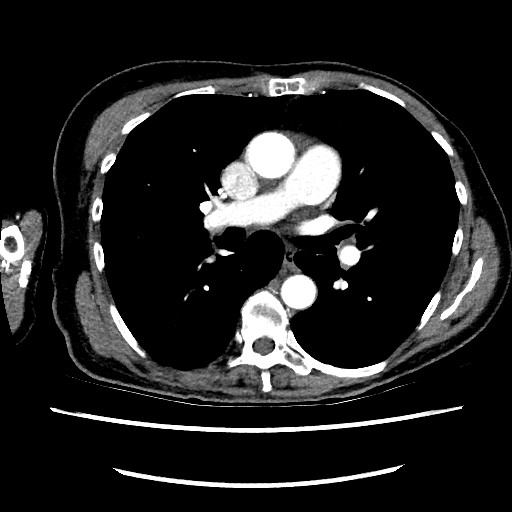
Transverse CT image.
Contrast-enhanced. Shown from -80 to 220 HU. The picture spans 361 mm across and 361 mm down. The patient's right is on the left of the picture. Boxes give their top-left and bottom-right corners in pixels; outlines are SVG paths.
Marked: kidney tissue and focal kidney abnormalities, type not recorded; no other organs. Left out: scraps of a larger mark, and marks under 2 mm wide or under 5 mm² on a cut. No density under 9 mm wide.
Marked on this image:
The slice lies above the level of the kidneys, by about 11 cm; no kidney tissue is cut.